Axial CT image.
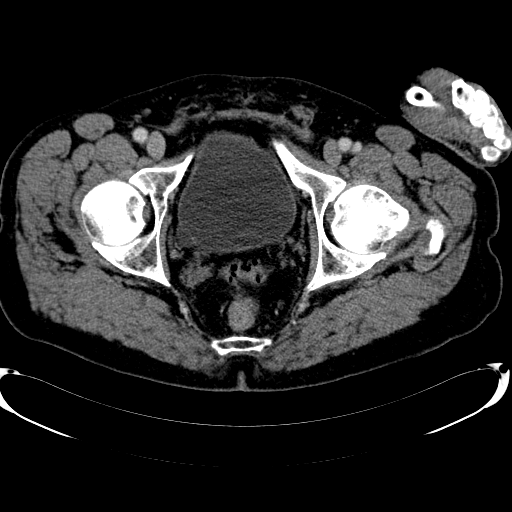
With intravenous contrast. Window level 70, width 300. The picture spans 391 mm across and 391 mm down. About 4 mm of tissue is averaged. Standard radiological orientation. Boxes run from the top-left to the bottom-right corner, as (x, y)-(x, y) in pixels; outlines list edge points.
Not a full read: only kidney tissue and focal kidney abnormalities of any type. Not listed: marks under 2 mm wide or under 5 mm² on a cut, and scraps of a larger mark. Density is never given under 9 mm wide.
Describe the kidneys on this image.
No kidney is on this slice, which lies roughly 16 cm below the level of the kidneys.